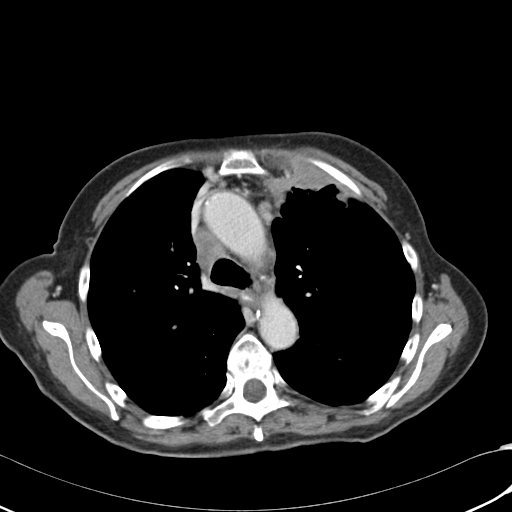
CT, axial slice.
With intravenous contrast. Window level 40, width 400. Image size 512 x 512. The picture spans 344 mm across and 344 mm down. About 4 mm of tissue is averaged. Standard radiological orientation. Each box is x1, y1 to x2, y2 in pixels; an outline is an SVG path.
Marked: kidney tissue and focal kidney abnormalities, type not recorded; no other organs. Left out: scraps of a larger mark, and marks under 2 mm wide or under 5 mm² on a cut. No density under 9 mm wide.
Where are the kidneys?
No kidney is on this slice, which lies about 16 cm above the level of the kidneys.
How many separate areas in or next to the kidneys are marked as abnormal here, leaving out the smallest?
None.